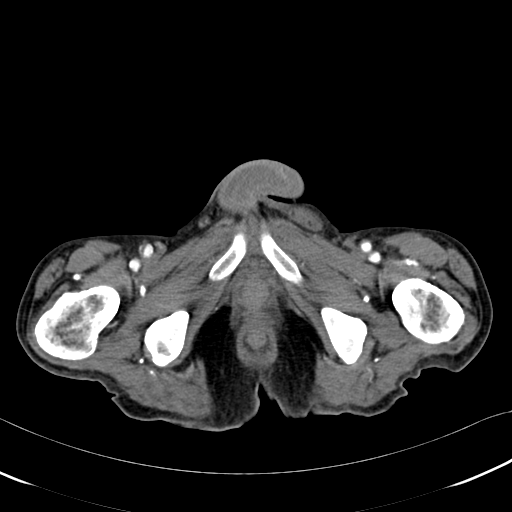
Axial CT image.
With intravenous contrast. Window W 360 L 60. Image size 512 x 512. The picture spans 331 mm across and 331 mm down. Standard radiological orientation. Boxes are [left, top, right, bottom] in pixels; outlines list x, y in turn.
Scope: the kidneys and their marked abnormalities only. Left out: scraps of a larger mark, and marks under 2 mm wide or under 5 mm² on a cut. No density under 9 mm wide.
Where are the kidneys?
No kidney is on this slice, which lies about 23 cm below the level of the kidneys.
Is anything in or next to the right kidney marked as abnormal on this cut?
No.
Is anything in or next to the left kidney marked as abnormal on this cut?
No.